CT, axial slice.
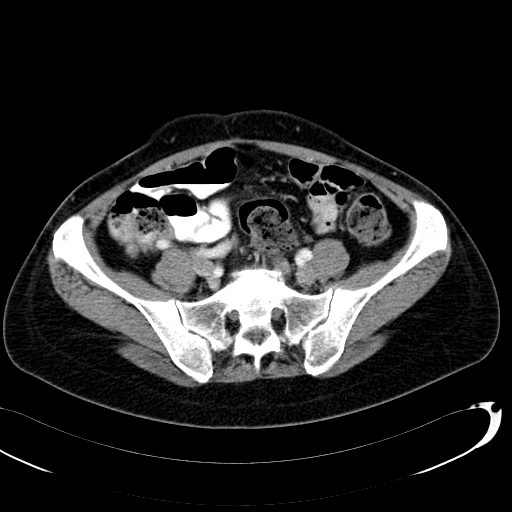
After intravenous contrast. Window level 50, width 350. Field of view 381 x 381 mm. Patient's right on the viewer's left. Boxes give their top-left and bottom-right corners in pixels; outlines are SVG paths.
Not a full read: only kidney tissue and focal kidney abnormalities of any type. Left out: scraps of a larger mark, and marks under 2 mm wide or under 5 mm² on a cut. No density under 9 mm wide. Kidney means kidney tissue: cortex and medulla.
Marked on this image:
No kidney is on this slice, which lies roughly 6 cm below the level of the kidneys.